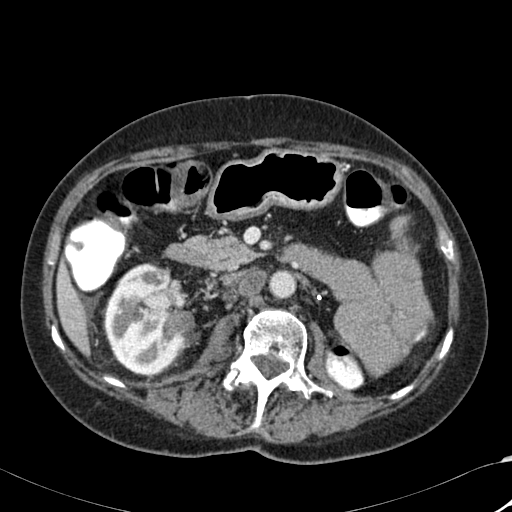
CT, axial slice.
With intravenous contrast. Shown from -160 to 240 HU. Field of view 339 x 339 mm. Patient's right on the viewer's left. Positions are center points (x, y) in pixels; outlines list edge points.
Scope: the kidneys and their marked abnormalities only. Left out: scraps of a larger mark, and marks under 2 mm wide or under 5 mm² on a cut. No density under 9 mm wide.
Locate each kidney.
Right kidney tissue: outline (139, 266) (152, 266) (162, 270) (170, 271) (170, 284) (172, 287) (172, 291) (170, 292) (174, 294) (185, 294) (184, 304) (180, 303) (172, 306) (183, 309) (182, 312) (184, 313) (181, 319) (186, 327) (188, 327) (191, 324) (190, 320) (192, 317) (195, 318) (197, 331) (199, 334) (199, 339) (195, 343) (195, 345) (193, 343) (189, 347) (180, 351) (169, 364) (159, 372) (153, 374) (140, 374) (134, 372) (121, 362) (113, 352) (112, 346) (105, 332) (105, 318) (108, 310) (108, 305) (115, 293) (116, 287) (128, 272), at the level of its mid portion. There is no left kidney.
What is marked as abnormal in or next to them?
- Abnormality of the right kidney, medial part, 0.9 x 0.7 cm, at center (186, 320).